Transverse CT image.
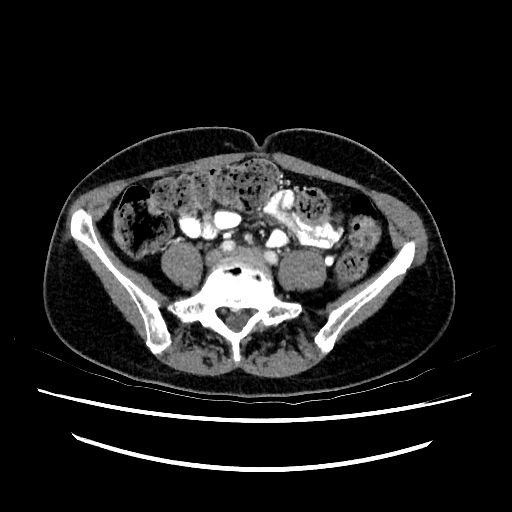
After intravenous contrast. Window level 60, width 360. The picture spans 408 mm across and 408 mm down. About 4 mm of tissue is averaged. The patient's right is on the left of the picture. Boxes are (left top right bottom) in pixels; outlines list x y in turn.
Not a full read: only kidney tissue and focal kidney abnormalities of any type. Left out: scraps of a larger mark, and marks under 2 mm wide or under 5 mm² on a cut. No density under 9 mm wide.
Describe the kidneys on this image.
No kidney is on this slice, which lies about 5 cm below the level of the kidneys.